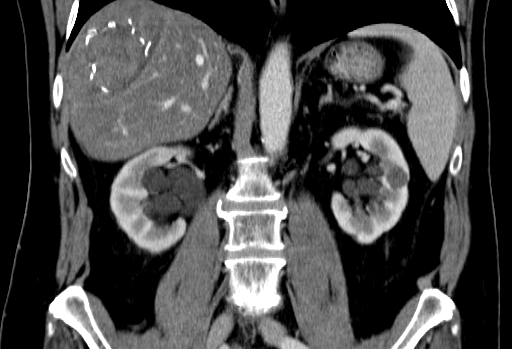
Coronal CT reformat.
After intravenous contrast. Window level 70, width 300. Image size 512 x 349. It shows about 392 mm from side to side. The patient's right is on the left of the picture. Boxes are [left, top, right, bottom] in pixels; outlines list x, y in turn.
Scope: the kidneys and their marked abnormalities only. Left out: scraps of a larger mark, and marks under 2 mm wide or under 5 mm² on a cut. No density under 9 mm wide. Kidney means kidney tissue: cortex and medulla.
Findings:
The right renal parenchyma is at [109, 145, 189, 255]. Left kidney tissue: outline [348, 127, 355, 127, 360, 130, 380, 129, 388, 133, 397, 142, 409, 168, 409, 174, 400, 167, 394, 167, 386, 172, 385, 177, 387, 183, 393, 190, 400, 190, 404, 185, 408, 184, 408, 201, 396, 225, 390, 231, 387, 231, 381, 235, 374, 243, 368, 245, 359, 243, 341, 228, 333, 213, 331, 202, 334, 193, 340, 193, 342, 196, 344, 196, 354, 210, 355, 208, 360, 208, 364, 212, 367, 213, 374, 208, 374, 204, 377, 200, 377, 192, 381, 185, 381, 174, 378, 169, 378, 161, 371, 153, 356, 142, 350, 143, 345, 148, 334, 148, 332, 145, 332, 138, 334, 135].
[{"finding": "abnormality", "kidney": "left", "size": "1.9 x 1.8 cm", "density": "about 35 HU inside, lower than the kidney tissue beside it (about 85 HU)", "location": "[384, 165, 410, 191]"}]
No abnormality is recorded in the right kidney on this cut.